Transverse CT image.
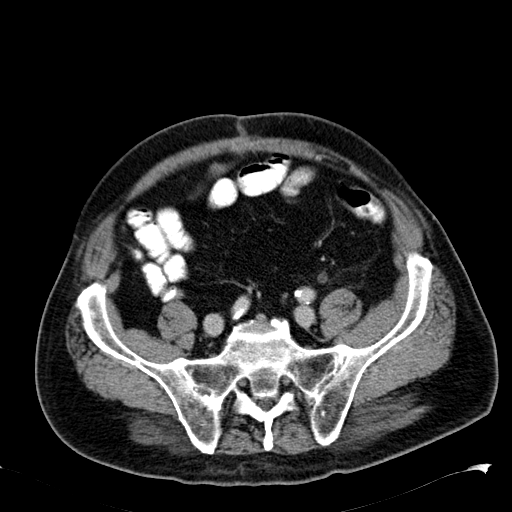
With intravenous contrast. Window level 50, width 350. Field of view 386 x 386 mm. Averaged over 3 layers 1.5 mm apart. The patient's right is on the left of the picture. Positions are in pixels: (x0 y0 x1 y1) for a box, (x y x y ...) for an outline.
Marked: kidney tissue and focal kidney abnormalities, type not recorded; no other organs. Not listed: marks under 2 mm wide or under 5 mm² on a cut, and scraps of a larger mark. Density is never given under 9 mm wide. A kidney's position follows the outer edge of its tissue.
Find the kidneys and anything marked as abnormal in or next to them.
No kidney is on this slice, which lies about 5 cm below the level of the kidney.